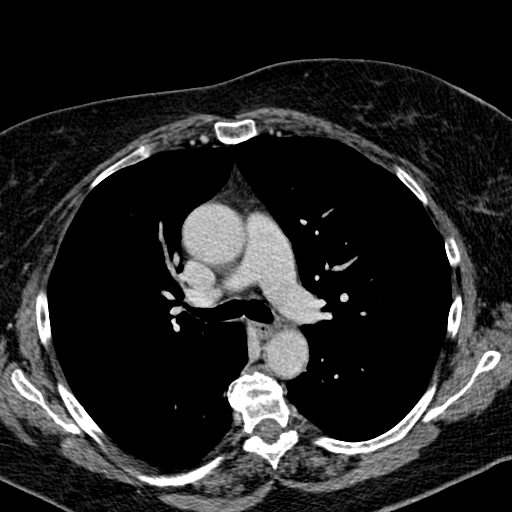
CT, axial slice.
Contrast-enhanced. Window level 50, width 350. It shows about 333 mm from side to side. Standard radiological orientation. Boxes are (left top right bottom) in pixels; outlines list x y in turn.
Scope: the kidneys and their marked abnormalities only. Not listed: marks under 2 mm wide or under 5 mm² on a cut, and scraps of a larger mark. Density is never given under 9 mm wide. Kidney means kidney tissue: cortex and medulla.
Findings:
This slice is roughly 15 cm above the level of the kidneys and shows no kidney.